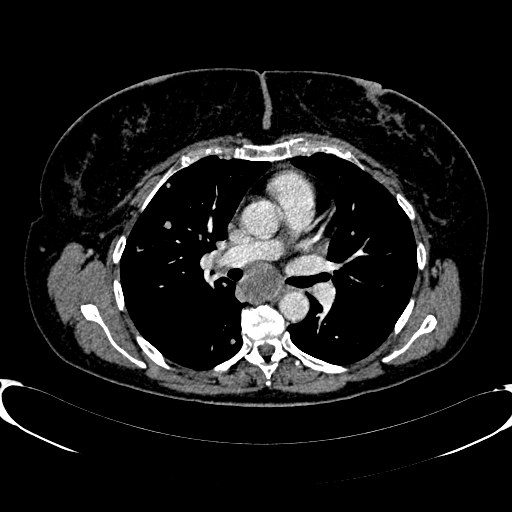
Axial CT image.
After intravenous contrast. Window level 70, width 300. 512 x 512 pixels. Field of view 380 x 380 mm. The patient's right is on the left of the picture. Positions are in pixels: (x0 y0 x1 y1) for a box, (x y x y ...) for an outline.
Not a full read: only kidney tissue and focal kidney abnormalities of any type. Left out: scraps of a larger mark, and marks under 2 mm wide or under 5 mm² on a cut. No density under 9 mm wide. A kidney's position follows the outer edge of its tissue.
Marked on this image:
The slice lies above the level of the kidneys, by about 11 cm; no kidney tissue is cut.